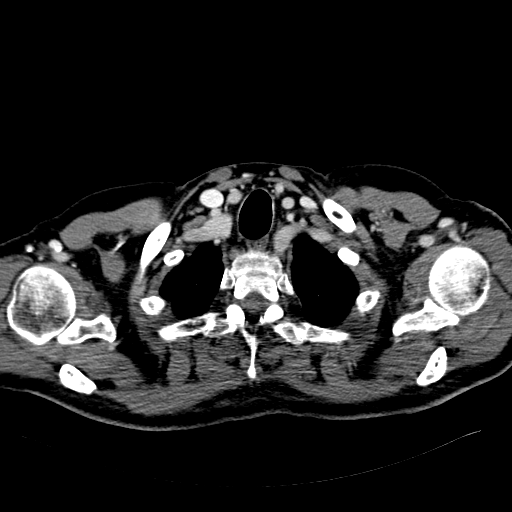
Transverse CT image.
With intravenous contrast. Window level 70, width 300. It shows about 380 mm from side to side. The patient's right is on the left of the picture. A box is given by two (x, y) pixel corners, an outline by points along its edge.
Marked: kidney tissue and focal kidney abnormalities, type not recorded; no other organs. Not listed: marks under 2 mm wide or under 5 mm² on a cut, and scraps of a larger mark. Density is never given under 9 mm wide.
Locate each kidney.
No kidney is on this slice, which lies about 25 cm above the level of the kidneys.
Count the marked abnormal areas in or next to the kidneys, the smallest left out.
None.